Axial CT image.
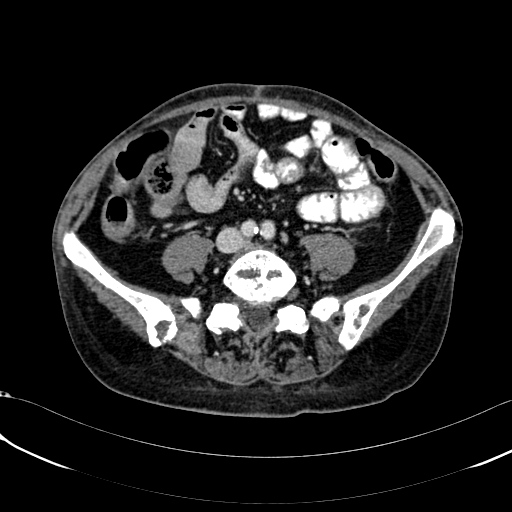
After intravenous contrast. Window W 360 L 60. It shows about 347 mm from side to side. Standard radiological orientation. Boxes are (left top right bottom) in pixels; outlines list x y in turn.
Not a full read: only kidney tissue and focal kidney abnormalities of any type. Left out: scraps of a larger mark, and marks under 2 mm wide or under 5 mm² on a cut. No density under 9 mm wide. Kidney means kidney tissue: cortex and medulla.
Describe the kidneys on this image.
No kidney is on this slice, which lies about 3 cm below the level of the kidneys.